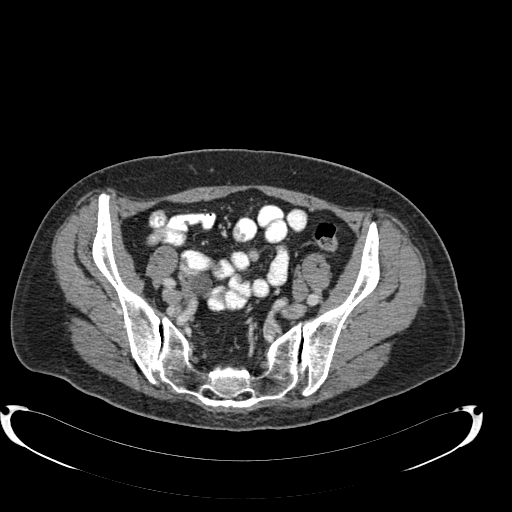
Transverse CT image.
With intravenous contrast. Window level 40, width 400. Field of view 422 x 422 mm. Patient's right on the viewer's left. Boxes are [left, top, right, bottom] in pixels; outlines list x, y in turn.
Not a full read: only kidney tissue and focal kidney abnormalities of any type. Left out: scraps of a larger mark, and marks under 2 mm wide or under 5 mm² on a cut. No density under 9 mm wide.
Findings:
No kidney is on this slice, which lies roughly 10 cm below the level of the kidneys.